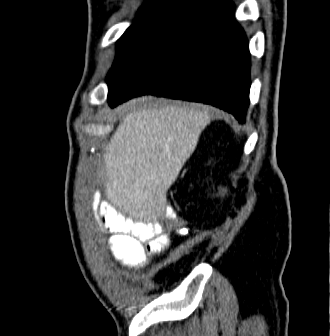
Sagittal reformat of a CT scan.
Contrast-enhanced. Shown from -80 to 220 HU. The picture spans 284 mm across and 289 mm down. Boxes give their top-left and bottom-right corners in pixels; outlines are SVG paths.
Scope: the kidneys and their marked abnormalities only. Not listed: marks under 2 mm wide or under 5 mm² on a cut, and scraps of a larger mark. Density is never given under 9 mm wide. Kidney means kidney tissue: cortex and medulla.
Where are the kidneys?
Right kidney tissue: x1=216 y1=184 x2=230 y2=195.
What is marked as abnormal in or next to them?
Right renal focal lesion, at x1=209 y1=192 x2=220 y2=198; seen only at its margin on this cut.